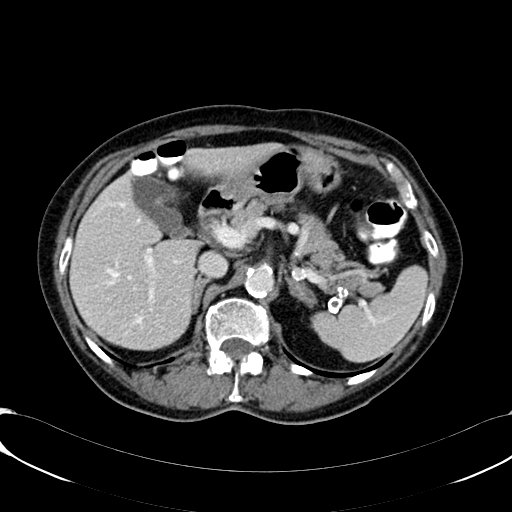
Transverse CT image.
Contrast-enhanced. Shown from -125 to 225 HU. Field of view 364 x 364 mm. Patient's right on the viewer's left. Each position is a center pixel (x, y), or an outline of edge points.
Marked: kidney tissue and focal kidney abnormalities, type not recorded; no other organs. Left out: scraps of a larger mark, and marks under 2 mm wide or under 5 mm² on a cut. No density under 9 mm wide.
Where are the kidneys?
The slice lies above the level of the kidneys, by less than 3 cm; no kidney tissue is cut.
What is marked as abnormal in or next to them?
None.